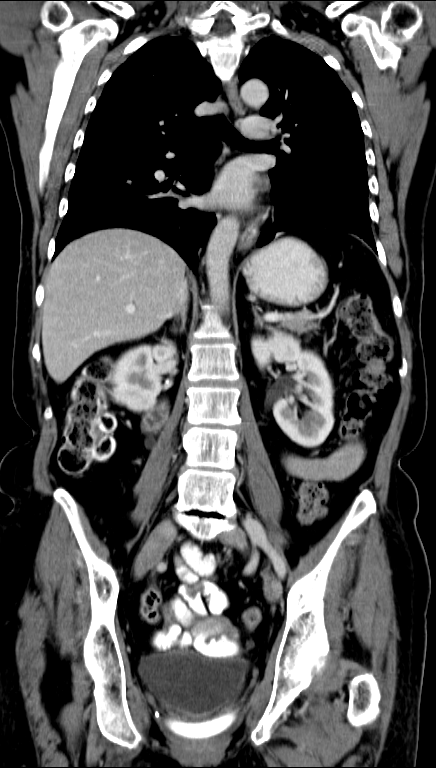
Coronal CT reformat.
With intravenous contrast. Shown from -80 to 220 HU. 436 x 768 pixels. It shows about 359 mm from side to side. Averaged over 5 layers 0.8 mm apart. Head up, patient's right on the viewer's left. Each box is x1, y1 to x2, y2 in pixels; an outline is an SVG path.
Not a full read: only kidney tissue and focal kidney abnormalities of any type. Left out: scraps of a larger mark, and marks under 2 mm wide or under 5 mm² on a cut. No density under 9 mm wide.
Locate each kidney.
Right kidney tissue: x1=110 y1=339 x2=176 y2=414. Left kidney x1=250 y1=331 x2=335 y2=450.
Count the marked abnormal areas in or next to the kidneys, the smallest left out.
None.
No focal abnormality is marked in either kidney on this image.